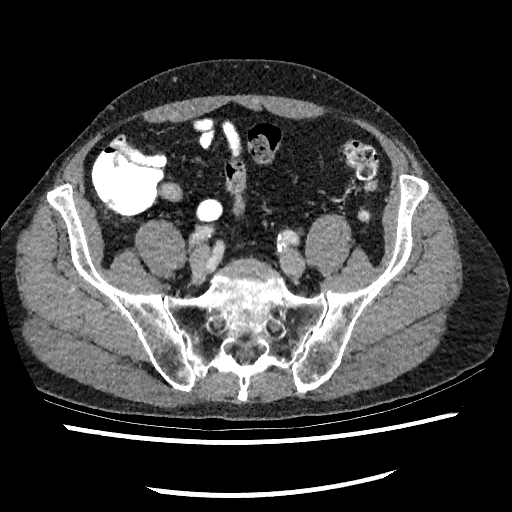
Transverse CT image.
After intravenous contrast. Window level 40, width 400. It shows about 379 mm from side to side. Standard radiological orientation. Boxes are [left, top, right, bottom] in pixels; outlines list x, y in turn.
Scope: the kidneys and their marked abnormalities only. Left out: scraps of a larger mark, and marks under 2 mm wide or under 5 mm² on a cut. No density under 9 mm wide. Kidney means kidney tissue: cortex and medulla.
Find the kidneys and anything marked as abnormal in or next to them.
The slice lies below the level of the kidneys, by about 10 cm; no kidney tissue is cut.